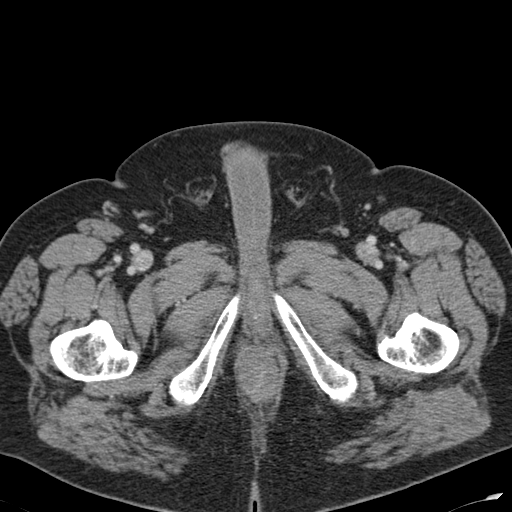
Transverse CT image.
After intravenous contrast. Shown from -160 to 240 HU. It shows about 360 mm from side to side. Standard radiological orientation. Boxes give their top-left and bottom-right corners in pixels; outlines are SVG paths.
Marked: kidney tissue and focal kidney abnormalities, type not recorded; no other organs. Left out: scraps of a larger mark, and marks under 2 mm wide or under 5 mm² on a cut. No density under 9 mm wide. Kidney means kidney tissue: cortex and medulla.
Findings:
The slice lies below the level of the kidneys, by about 25 cm; no kidney tissue is cut.